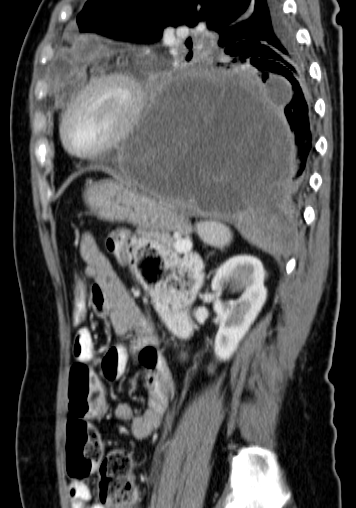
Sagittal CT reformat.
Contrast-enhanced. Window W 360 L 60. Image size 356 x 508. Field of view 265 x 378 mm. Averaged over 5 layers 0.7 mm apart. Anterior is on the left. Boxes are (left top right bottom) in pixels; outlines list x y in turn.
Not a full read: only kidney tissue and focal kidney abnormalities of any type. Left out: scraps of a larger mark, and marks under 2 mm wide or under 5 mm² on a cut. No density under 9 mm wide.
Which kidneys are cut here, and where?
Left kidney tissue: (210 253 268 363).
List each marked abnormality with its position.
No lesion is recorded in the left kidney on this cut.